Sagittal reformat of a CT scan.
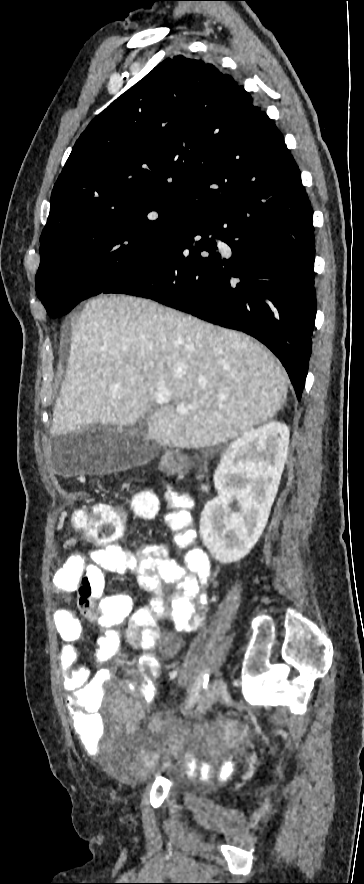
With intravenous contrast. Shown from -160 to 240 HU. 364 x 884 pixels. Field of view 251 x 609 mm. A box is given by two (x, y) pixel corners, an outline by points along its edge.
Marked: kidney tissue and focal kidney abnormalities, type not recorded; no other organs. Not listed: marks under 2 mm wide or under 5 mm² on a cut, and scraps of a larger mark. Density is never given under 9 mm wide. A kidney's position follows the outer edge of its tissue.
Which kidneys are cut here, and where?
Right kidney (197, 422)-(291, 564).
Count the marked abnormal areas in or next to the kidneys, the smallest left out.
None.
The right kidney shows no marked abnormality here.